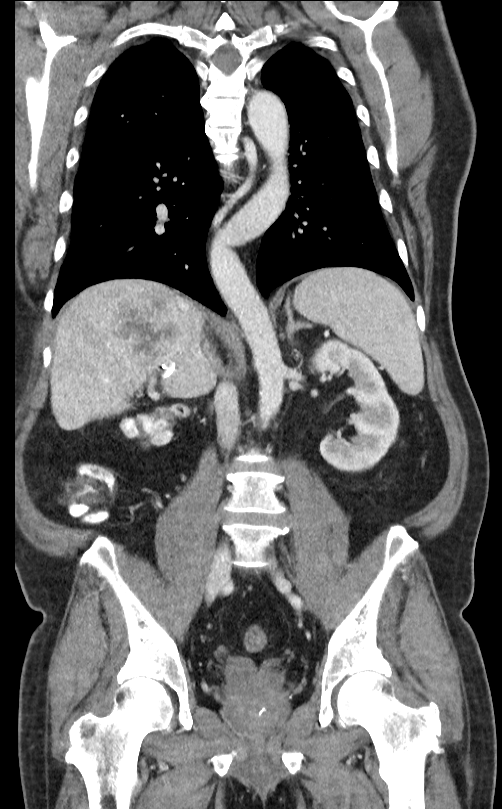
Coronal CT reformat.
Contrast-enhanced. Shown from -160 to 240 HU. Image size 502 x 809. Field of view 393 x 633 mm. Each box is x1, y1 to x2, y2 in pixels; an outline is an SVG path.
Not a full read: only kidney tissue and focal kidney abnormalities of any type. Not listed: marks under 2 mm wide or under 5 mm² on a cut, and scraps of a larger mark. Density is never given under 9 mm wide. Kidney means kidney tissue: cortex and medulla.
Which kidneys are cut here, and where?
The right renal fossa holds no kidney. Left kidney tissue: x1=312 y1=340 x2=401 y2=472.
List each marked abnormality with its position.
No focal abnormality is marked in the left kidney on this image.